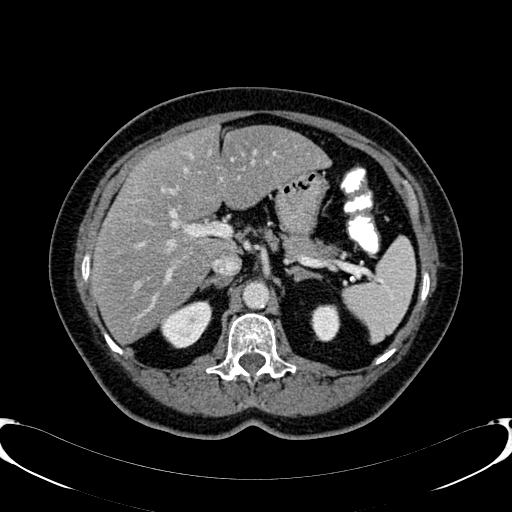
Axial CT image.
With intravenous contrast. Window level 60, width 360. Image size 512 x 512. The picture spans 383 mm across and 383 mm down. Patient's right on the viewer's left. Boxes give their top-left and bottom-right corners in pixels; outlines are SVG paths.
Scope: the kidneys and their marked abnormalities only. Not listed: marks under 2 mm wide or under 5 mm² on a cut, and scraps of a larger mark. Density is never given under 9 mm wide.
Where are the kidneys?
Right kidney tissue: x1=159 y1=299 x2=213 y2=350, at the level of its upper pole. The left renal parenchyma is at x1=310 y1=303 x2=341 y2=343, cut through its upper pole.
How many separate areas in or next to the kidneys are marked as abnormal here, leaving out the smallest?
None.
No focal abnormality is marked in either kidney on this image.